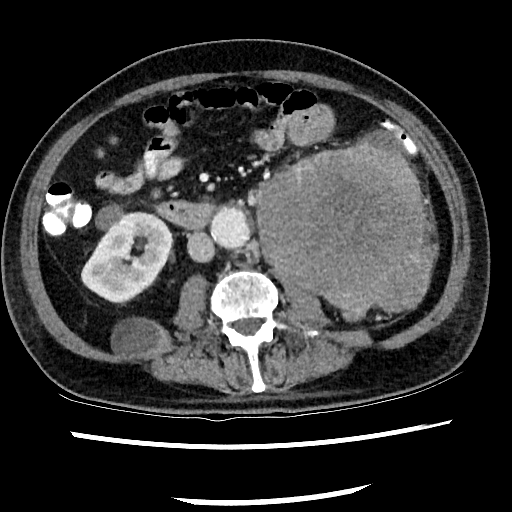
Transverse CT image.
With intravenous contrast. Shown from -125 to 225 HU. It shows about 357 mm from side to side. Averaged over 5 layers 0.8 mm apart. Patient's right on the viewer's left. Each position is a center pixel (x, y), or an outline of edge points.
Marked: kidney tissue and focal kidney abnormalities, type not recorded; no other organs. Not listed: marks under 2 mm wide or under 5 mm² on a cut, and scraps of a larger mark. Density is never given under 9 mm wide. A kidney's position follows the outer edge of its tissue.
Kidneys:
Right kidney tissue: outline (137, 213) (147, 214) (157, 218) (165, 225) (172, 237) (171, 251) (169, 253) (168, 260) (158, 274) (154, 283) (150, 287) (128, 302) (111, 302) (91, 290) (84, 283) (82, 272) (98, 244) (109, 231) (110, 228) (118, 223) (123, 216). No left kidney tissue is outlined on this cut, only the lesion.
| Finding | Site and notes | Size | Density | Location |
|---|---|---|---|---|
| lesion, right kidney | anterior part | 22 by 18 mm | about 40 HU inside, darker than the nearby kidney tissue (about 165 HU) | outline (114, 204) (122, 208) (122, 210) (126, 216) (124, 216) (119, 223) (114, 225) (110, 229) (109, 232) (106, 233) (96, 225) (96, 217) (103, 208) (108, 206) (112, 206) |
| lesion, left kidney | - | 136 by 130 mm | about 55 HU inside | outline (380, 130) (390, 133) (401, 144) (406, 152) (408, 160) (416, 171) (425, 196) (432, 224) (433, 242) (436, 249) (436, 264) (426, 286) (424, 294) (416, 306) (402, 312) (387, 312) (383, 309) (376, 307) (368, 310) (365, 313) (362, 320) (358, 322) (346, 322) (343, 317) (343, 311) (337, 305) (328, 300) (323, 299) (325, 297) (324, 297) (314, 296) (286, 284) (278, 275) (270, 263) (261, 244) (257, 216) (258, 203) (262, 187) (266, 181) (271, 177) (298, 164) (314, 154) (320, 154) (326, 151) (344, 151) (349, 149) (370, 132) |